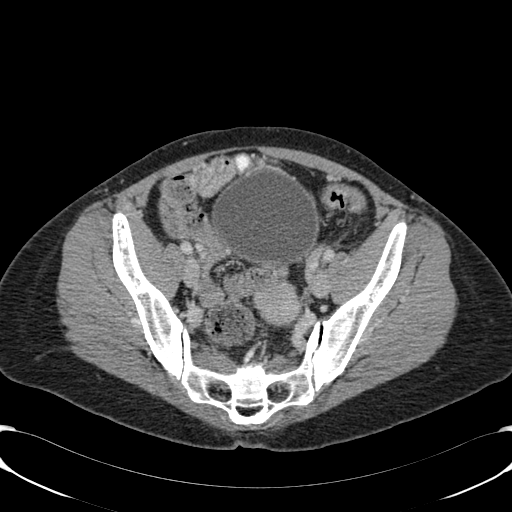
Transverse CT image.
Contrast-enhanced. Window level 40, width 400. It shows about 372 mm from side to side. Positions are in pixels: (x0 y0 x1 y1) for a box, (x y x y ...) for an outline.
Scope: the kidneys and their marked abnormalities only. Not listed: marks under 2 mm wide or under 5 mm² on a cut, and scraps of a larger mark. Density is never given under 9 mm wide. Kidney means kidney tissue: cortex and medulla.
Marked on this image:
No kidney is on this slice, which lies about 9 cm below the level of the kidneys.